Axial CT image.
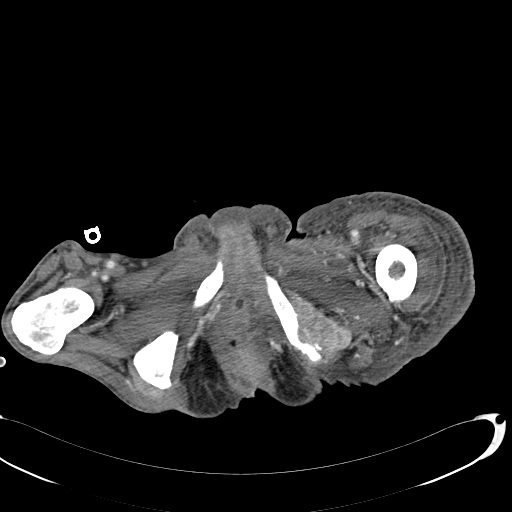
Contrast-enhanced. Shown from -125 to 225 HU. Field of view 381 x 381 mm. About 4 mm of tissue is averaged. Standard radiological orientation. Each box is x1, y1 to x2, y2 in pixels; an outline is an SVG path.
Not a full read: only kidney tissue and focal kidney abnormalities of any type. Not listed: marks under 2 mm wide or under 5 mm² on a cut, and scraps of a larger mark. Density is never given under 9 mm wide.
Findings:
No kidney is on this slice, which lies about 17 cm below the level of the kidney.